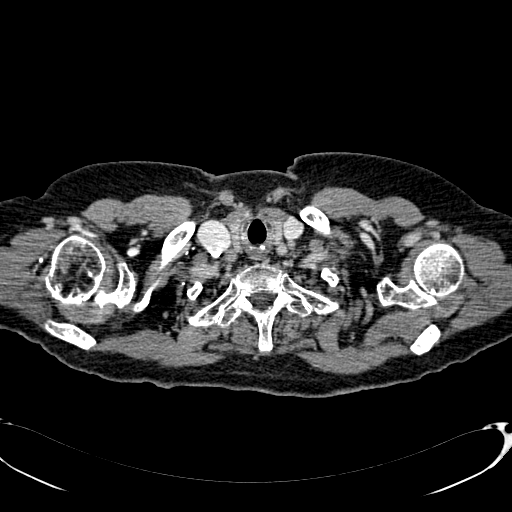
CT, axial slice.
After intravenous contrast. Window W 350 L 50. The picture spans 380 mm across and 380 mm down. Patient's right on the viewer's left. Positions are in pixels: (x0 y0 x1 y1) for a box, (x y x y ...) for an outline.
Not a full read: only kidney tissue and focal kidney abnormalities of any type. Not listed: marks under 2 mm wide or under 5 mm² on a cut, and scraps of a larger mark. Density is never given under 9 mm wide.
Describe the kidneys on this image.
This slice is roughly 26 cm above the level of the kidneys and shows no kidney.